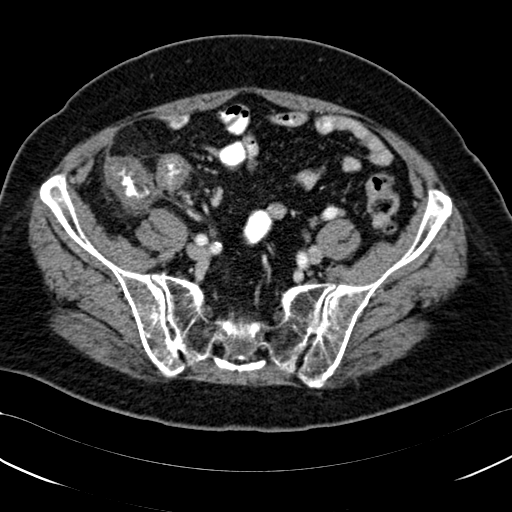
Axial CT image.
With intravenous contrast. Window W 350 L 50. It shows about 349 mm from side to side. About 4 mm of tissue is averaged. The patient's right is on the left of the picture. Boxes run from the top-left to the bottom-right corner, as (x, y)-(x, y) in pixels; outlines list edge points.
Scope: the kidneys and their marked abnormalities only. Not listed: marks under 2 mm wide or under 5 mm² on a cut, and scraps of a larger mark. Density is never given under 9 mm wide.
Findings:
No kidney is on this slice, which lies roughly 7 cm below the level of the kidneys.